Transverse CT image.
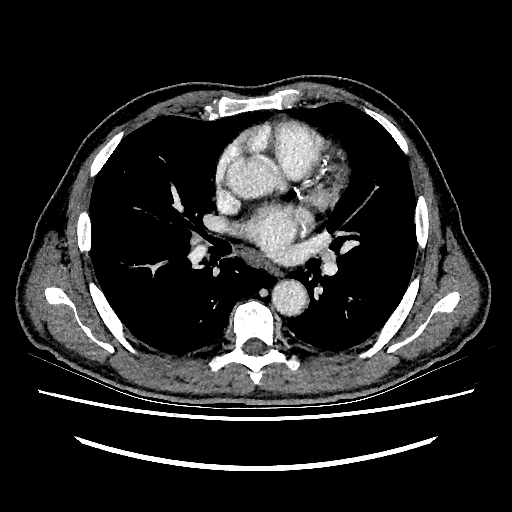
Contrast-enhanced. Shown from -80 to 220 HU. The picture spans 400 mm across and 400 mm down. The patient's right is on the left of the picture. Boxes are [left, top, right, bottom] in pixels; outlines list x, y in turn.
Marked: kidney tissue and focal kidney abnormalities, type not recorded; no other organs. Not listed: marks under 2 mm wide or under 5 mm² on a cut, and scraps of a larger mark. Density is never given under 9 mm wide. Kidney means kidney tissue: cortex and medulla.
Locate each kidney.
No kidney is on this slice, which lies roughly 11 cm above the level of the kidneys.
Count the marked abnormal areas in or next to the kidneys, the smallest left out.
None.